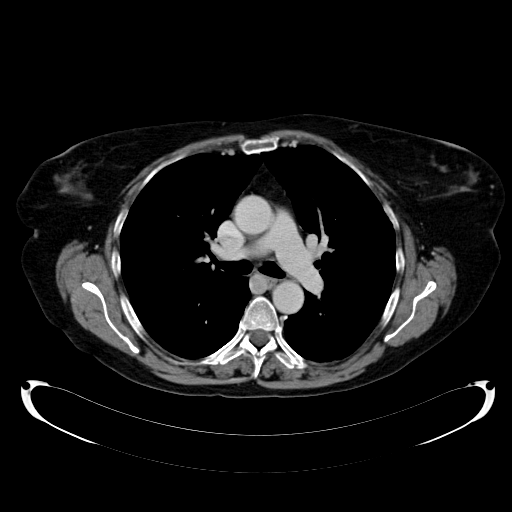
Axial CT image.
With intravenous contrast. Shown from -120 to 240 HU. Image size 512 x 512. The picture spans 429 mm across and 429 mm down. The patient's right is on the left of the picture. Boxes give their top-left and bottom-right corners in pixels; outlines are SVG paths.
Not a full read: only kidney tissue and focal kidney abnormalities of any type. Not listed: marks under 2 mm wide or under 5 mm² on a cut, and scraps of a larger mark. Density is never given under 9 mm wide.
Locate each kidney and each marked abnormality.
The slice lies above the level of the kidney, by roughly 15 cm; no kidney tissue is cut.